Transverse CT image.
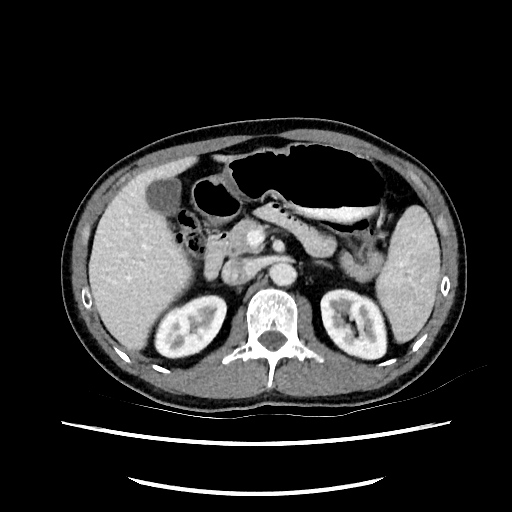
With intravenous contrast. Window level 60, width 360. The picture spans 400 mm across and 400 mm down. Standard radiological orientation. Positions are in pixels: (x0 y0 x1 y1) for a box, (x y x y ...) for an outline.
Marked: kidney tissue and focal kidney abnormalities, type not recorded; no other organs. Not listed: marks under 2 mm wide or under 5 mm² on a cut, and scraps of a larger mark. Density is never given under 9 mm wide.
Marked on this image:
Right kidney (154 294 228 361); the slice crosses its upper pole. Left kidney tissue: (318 287 388 362).
No focal abnormality is marked in either kidney on this image.